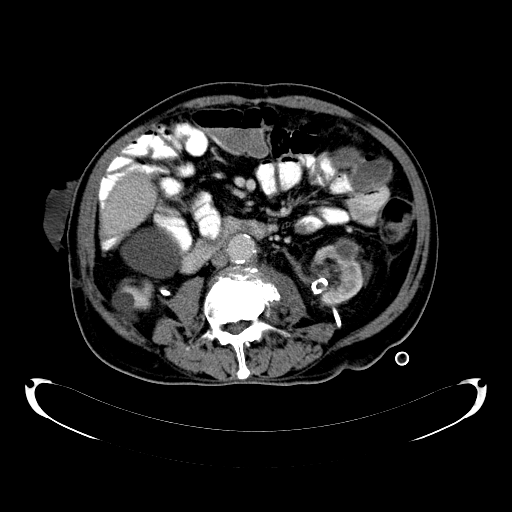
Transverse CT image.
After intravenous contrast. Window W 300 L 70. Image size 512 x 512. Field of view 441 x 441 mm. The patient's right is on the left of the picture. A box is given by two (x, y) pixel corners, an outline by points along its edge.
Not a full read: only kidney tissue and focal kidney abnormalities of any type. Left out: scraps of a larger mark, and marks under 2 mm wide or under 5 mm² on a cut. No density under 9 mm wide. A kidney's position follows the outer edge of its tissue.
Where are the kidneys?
Right kidney tissue: outline (145, 281) (149, 281) (151, 285) (150, 302) (147, 307) (135, 311) (134, 310) (134, 299) (130, 293) (124, 291) (124, 286) (129, 283) (132, 286) (135, 287) (143, 287). Left kidney tissue: outline (331, 242) (335, 243) (335, 252) (342, 259) (349, 262) (357, 259) (363, 274) (363, 288) (356, 296) (349, 301) (340, 304) (339, 306) (323, 306) (321, 303) (322, 293) (329, 288) (337, 286) (340, 282) (340, 265) (339, 264) (337, 266) (337, 263) (334, 258) (330, 258) (323, 265) (319, 265) (314, 262) (314, 254) (320, 247).
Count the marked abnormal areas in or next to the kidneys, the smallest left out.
Three.
- The right kidney has an abnormality of 4.1 x 2.1 cm, posterolateral part, outline (127, 278) (132, 278) (133, 282) (129, 282) (124, 287) (124, 290) (126, 292) (131, 293) (133, 296) (134, 298) (134, 310) (138, 317) (138, 321) (131, 326) (120, 322) (116, 318) (116, 310) (112, 307) (112, 295) (119, 288) (118, 287) (119, 284) (124, 279); about 5 HU inside, near water density, hypodense to the adjacent parenchyma (95 HU).
- 5.4 x 4.4 cm abnormality of the right kidney, outline (148, 226) (161, 226) (168, 229) (175, 235) (180, 244) (182, 252) (181, 267) (171, 278) (149, 276) (131, 269) (125, 264) (120, 256) (120, 249) (124, 242) (130, 238) (134, 233); separate from the kidney tissue on this cut, joined to it elsewhere; attenuation near 15 HU.
- The left kidney has an abnormality of 2.3 x 2.0 cm, anterior part, at (333, 236)-(359, 263); about 30 HU inside, darker than the nearby kidney tissue (about 85 HU).